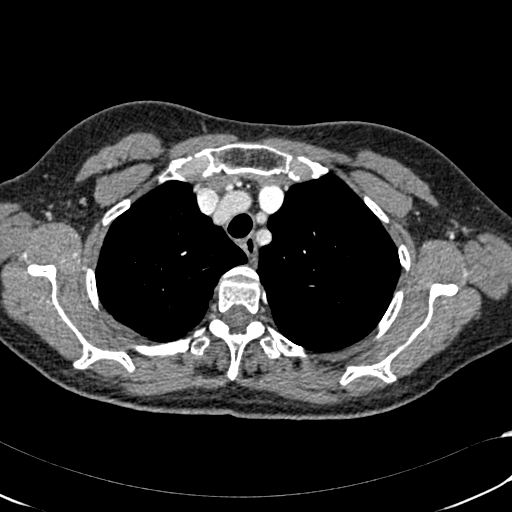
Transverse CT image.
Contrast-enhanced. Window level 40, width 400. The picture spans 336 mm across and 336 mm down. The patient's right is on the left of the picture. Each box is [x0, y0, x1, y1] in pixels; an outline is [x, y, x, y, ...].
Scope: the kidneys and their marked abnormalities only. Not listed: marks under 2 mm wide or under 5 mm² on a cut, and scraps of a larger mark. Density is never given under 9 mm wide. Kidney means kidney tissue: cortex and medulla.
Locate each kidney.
This slice is about 22 cm above the level of the kidneys and shows no kidney.
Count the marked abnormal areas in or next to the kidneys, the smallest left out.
None.